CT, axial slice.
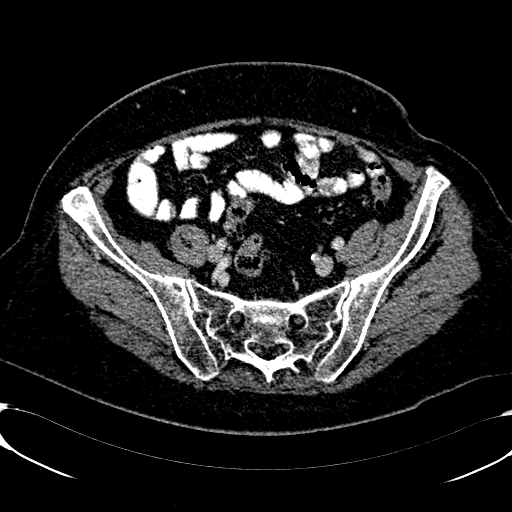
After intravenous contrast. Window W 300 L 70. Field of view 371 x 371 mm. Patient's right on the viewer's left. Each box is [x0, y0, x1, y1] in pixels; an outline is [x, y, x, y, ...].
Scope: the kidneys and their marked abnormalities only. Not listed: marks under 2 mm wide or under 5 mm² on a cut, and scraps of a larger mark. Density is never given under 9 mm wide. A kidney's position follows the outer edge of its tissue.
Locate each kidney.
No kidney is on this slice, which lies about 8 cm below the level of the kidneys.
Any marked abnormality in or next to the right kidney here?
No.
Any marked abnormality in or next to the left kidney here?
No.